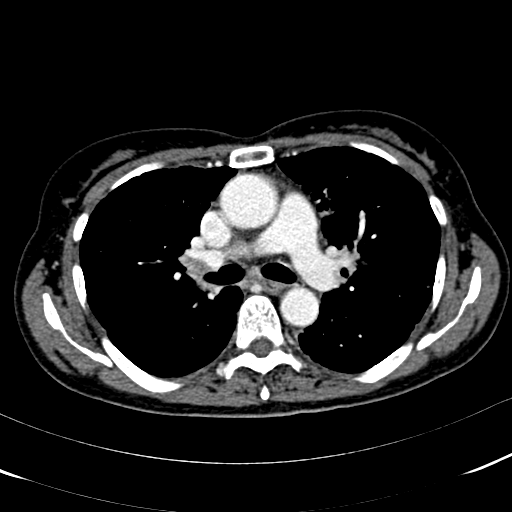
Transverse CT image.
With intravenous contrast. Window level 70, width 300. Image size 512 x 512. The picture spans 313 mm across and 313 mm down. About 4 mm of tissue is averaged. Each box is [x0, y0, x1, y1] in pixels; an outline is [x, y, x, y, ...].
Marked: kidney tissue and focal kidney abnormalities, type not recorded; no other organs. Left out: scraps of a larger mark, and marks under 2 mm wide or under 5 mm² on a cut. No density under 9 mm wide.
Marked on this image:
No kidney is on this slice, which lies about 13 cm above the level of the kidneys.